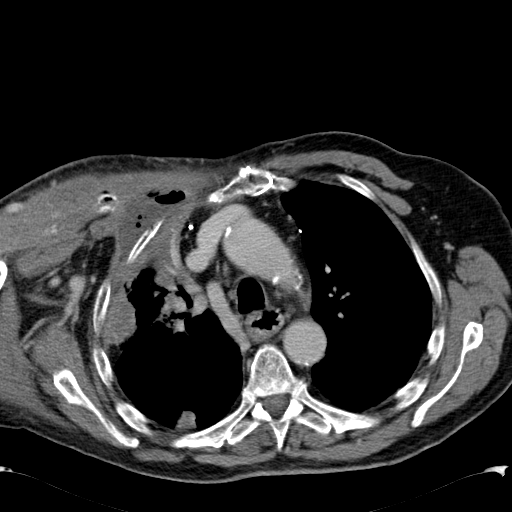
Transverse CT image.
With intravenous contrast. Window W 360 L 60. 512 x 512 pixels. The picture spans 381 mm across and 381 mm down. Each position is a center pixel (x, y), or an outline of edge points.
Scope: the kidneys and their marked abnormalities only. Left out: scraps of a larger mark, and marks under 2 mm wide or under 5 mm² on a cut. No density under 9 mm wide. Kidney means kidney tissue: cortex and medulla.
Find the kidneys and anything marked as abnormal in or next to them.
This slice is roughly 18 cm above the level of the kidneys and shows no kidney.